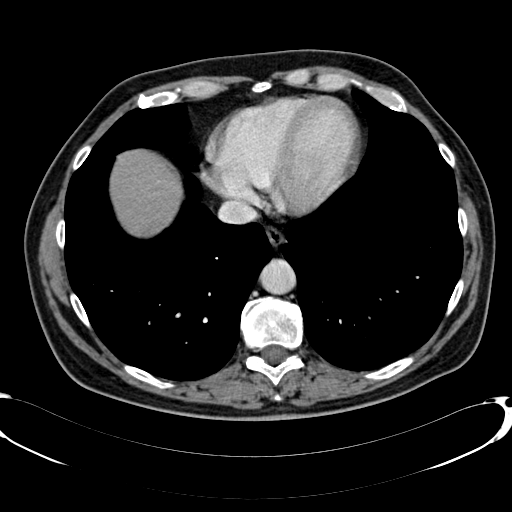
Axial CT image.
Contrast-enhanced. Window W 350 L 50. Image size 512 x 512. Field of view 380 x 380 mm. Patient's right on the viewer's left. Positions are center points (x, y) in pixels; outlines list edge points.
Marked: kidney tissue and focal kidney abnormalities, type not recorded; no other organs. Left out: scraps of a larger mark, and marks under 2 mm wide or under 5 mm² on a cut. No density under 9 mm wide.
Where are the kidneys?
The slice lies above the level of the kidneys, by roughly 4 cm; no kidney tissue is cut.
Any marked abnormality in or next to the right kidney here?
No.
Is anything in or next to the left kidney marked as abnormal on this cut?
No.